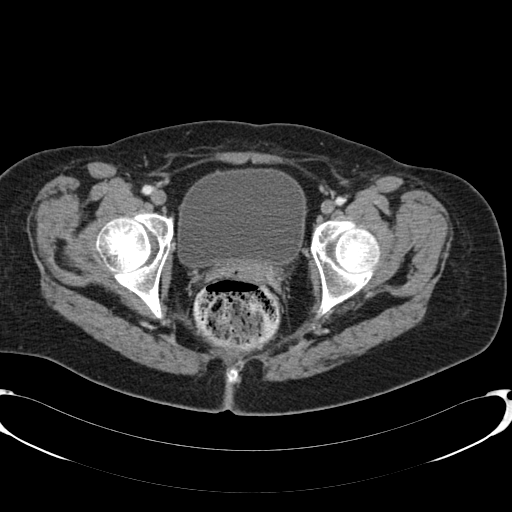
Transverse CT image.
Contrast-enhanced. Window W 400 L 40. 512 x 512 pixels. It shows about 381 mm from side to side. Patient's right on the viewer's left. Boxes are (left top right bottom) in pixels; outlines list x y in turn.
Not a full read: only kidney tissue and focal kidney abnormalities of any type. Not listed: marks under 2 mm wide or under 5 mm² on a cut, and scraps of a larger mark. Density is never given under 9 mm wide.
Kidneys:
No kidney is on this slice, which lies about 15 cm below the level of the kidneys.